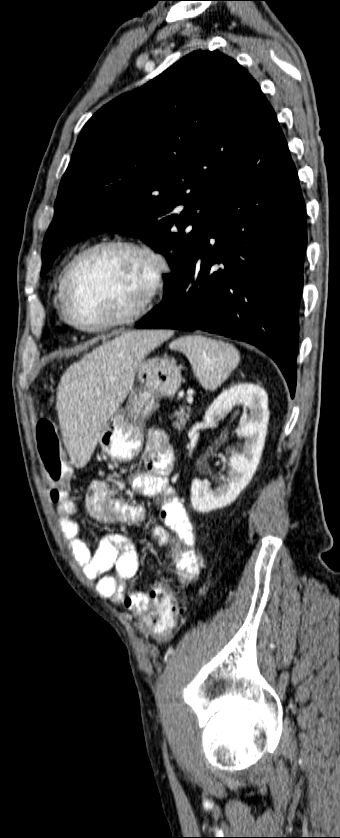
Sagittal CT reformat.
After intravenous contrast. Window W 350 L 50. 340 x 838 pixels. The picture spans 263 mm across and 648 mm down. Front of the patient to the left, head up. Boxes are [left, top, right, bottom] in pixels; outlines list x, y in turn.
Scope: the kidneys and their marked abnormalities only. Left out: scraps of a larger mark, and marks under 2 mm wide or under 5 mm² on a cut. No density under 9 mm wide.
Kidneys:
Left kidney tissue: outline [239, 382, 252, 382, 254, 384, 259, 384, 263, 387, 267, 394, 269, 415, 267, 434, 265, 436, 262, 455, 260, 457, 259, 464, 253, 478, 243, 488, 241, 493, 231, 504, 218, 510, 200, 512, 198, 510, 193, 509, 192, 500, 190, 498, 193, 480, 200, 479, 206, 485, 209, 485, 213, 488, 216, 487, 223, 481, 227, 474, 229, 458, 232, 455, 232, 452, 238, 450, 243, 443, 243, 441, 237, 436, 237, 432, 240, 427, 241, 421, 245, 415, 245, 411, 239, 405, 225, 417, 213, 423, 205, 422, 205, 413, 211, 403, 223, 390, 226, 390, 229, 386, 232, 386].
No lesion is recorded in the left kidney on this cut.